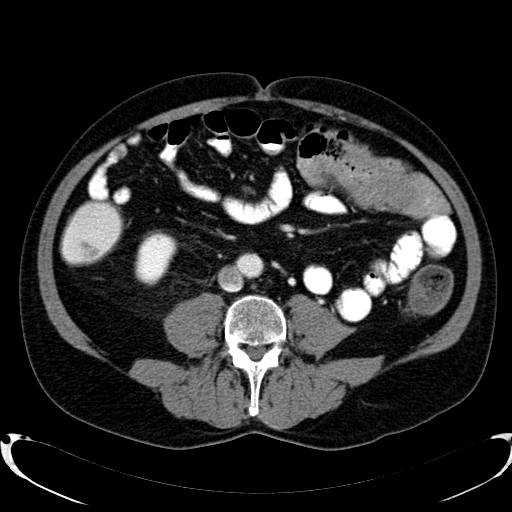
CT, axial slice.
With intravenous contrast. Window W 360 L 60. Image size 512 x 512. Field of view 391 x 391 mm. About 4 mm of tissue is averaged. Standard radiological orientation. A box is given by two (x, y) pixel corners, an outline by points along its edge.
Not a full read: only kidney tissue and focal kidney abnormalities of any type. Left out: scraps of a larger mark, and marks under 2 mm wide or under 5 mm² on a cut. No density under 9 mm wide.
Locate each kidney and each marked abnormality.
Right kidney (134, 231)-(179, 286), cut through its lower third. The left kidney is not seen on this cut.